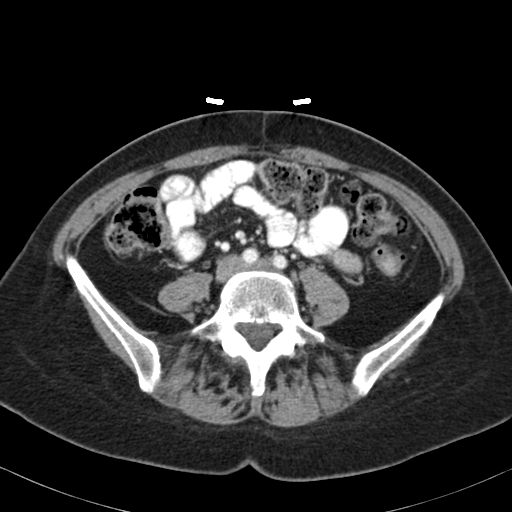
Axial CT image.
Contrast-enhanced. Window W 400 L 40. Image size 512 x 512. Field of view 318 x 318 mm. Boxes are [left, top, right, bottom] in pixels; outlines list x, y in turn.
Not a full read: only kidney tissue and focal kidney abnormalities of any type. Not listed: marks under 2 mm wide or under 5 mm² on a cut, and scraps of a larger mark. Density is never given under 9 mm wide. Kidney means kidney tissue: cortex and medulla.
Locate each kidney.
This slice is about 6 cm below the level of the kidneys and shows no kidney.
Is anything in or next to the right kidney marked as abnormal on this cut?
No.
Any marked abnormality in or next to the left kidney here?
No.